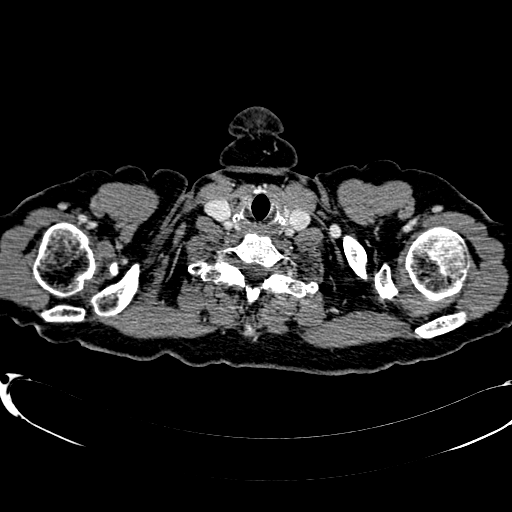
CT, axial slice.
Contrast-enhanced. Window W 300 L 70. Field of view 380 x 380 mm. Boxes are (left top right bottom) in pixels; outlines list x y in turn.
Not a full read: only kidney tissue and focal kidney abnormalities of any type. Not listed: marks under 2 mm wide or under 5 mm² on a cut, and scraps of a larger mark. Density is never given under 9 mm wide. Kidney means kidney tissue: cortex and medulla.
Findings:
No kidney is on this slice, which lies about 30 cm above the level of the kidneys.